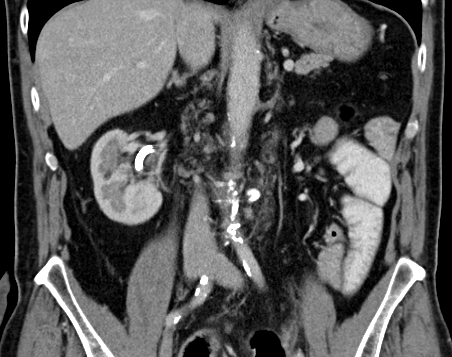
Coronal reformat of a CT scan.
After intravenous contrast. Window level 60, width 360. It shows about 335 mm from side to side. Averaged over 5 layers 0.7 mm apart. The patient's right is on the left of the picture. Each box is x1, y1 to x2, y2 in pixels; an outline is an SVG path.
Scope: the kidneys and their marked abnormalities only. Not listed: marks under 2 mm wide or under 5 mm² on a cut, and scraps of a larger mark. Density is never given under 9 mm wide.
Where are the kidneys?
Right kidney tissue: outline M112 129H123L128 134V142L126 148L118 157V163L120 165L125 166L126 174L128 177L127 182L129 183L131 181H135L138 184L141 185L152 181L156 184L162 197L160 207L155 215L147 221L136 225L124 224L109 218L102 210L95 196L94 183L90 171L92 151L98 139L106 132Z. The left kidney is absent.
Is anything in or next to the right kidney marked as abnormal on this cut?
Yes. Focal lesion of the right kidney, interpolar region, 8 x 5 mm, at x1=103 y1=170 x2=113 y2=181.
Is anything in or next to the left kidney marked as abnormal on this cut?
No.